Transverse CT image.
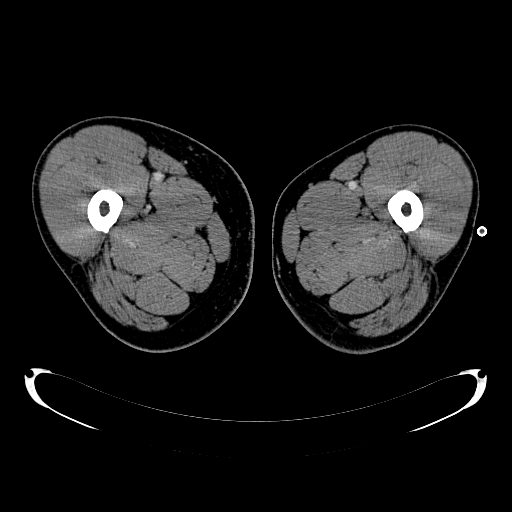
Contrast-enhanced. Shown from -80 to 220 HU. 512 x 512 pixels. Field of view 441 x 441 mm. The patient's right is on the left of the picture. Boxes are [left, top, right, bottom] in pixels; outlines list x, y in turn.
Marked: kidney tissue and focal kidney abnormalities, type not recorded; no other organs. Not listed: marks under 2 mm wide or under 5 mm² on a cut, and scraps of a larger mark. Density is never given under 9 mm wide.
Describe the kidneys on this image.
No kidney is on this slice, which lies roughly 28 cm below the level of the kidneys.